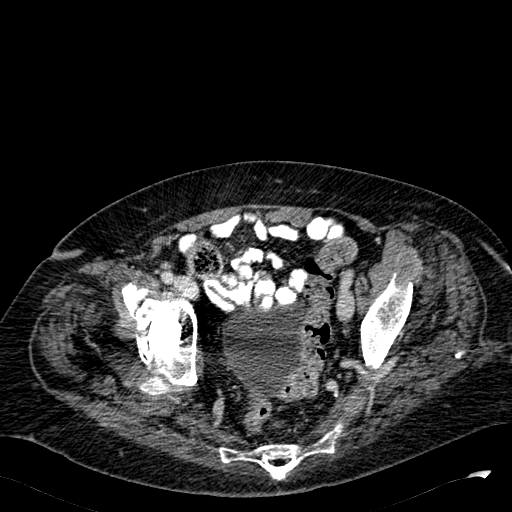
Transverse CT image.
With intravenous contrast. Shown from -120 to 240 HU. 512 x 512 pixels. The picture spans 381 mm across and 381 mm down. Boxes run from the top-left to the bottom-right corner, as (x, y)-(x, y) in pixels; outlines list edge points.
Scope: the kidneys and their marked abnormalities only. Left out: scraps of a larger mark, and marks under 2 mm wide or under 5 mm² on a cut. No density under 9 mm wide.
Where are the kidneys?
No kidney is on this slice, which lies about 10 cm below the level of the kidneys.
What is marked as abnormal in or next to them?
None.